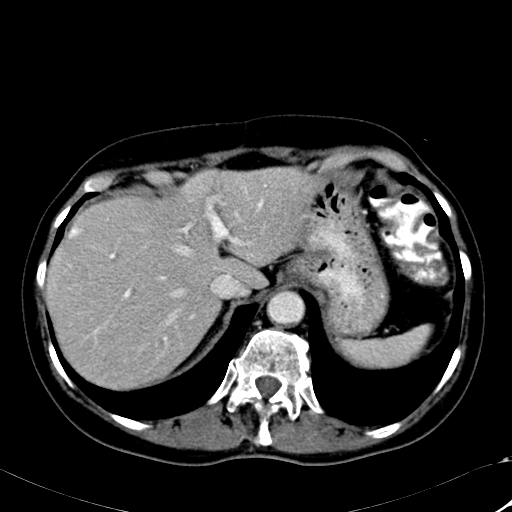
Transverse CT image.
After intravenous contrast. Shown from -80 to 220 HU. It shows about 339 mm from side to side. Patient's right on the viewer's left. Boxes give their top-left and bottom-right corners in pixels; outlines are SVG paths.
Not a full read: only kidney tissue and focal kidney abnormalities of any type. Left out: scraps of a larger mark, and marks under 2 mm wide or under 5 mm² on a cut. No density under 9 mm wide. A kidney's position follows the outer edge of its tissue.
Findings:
The slice lies above the level of the kidney, by less than 3 cm; no kidney tissue is cut.